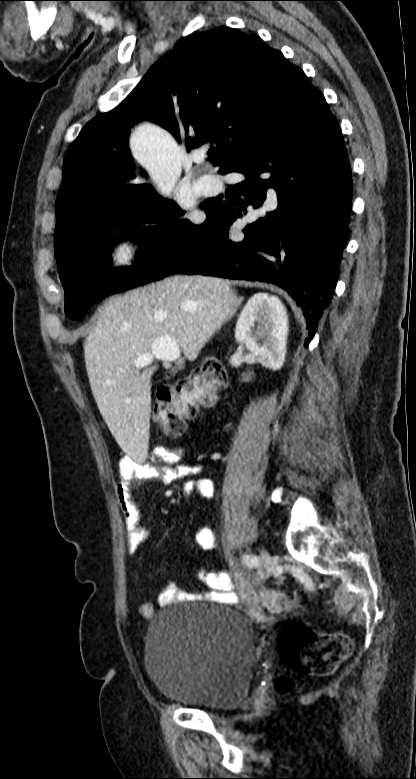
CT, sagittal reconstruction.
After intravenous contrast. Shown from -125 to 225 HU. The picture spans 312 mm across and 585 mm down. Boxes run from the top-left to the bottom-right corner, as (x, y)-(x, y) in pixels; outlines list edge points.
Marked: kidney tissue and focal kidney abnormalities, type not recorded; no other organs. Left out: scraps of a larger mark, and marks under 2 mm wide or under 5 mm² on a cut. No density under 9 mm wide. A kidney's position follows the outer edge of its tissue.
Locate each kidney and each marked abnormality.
Right kidney tissue: (233, 290)-(291, 372).
The right kidney shows no marked abnormality here.